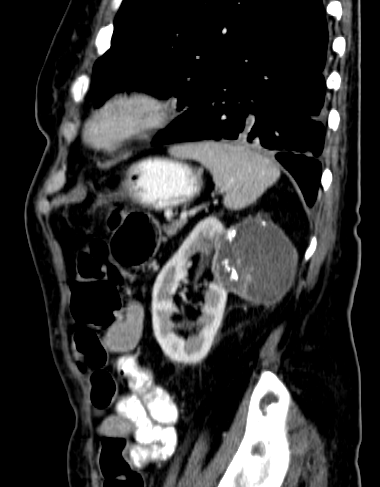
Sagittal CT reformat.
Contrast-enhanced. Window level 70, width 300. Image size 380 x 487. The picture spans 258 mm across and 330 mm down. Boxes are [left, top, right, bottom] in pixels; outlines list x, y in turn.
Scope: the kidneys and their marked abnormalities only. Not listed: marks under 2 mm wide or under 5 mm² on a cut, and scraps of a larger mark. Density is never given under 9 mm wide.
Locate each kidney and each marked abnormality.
Left kidney tissue: outline [209, 217, 217, 217, 221, 225, 226, 229, 225, 239, 216, 244, 211, 245, 214, 245, 216, 248, 216, 256, 214, 258, 212, 263, 212, 256, 210, 254, 205, 254, 201, 252, 196, 253, 195, 256, 189, 262, 189, 270, 177, 293, 173, 296, 173, 310, 171, 320, 176, 326, 178, 335, 186, 338, 188, 336, 193, 335, 196, 331, 196, 323, 202, 311, 202, 304, 205, 299, 207, 284, 213, 277, 211, 273, 212, 264, 217, 268, 216, 271, 219, 275, 217, 279, 220, 282, 220, 284, 226, 290, 231, 290, 232, 294, 227, 296, 228, 300, 225, 303, 223, 323, 215, 338, 214, 344, 203, 361, 191, 367, 188, 365, 175, 363, 169, 359, 156, 340, 153, 331, 152, 297, 158, 276, 166, 263, 181, 247, 184, 241, 199, 223, 203, 219].
Focal abnormality of the left kidney, posterior part, 6.2 x 5.5 cm, outline [249, 216, 261, 217, 266, 219, 282, 230, 295, 248, 298, 257, 296, 272, 293, 278, 293, 283, 291, 285, 292, 287, 280, 301, 273, 305, 249, 303, 230, 290, 225, 290, 219, 285, 220, 283, 217, 280, 219, 276, 216, 272, 216, 267, 213, 265, 215, 256, 215, 247, 210, 244, 215, 244, 219, 241, 222, 241, 225, 237, 224, 233, 227, 230, 232, 226, 241, 223]; mean about 45 HU, lower than the kidney tissue beside it (about 85 HU), partly over 300 HU.